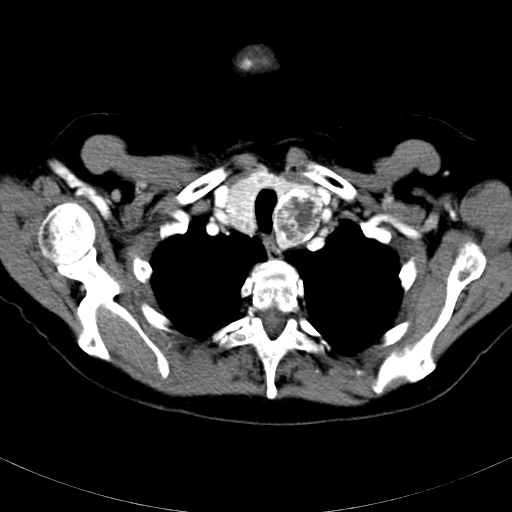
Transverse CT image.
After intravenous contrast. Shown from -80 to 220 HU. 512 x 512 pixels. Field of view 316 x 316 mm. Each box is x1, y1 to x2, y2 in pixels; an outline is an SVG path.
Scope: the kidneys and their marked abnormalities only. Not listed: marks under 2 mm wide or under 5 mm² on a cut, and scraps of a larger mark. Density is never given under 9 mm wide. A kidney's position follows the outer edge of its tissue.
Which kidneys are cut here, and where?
This slice is about 17 cm above the level of the kidneys and shows no kidney.
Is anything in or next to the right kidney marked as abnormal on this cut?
No.
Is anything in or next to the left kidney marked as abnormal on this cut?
No.